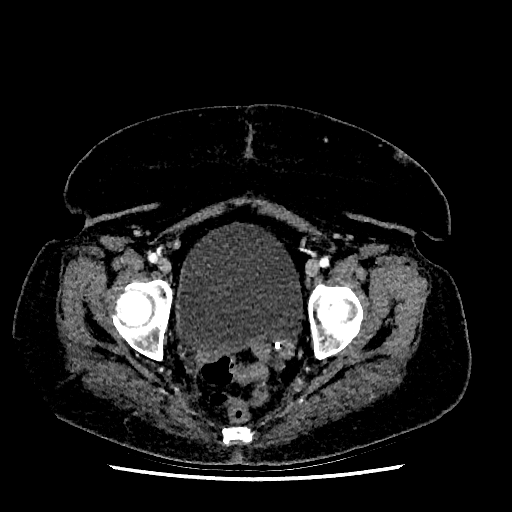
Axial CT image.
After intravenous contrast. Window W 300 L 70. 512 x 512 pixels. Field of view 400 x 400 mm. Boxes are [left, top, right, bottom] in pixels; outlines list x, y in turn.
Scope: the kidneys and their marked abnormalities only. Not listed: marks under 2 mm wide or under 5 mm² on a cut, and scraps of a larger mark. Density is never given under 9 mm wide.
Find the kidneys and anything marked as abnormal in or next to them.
The slice lies below the level of the kidneys, by roughly 12 cm; no kidney tissue is cut.